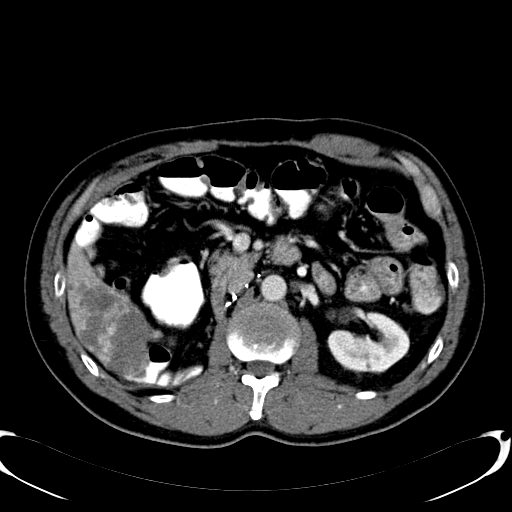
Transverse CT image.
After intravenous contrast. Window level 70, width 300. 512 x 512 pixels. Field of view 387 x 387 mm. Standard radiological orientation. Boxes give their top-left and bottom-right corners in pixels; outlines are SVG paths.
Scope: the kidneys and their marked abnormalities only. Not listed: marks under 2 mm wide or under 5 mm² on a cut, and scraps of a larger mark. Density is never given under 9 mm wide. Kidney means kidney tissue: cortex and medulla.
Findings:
There is no right kidney. Left kidney tissue: x1=326 y1=312 x2=412 y2=374.
0.5 x 0.3 cm abnormality of the left kidney, posterior part, at x1=366 y1=361 x2=371 y2=370.